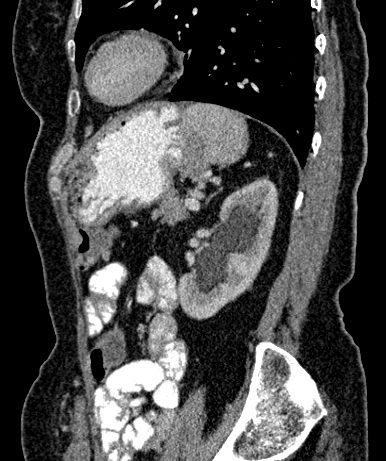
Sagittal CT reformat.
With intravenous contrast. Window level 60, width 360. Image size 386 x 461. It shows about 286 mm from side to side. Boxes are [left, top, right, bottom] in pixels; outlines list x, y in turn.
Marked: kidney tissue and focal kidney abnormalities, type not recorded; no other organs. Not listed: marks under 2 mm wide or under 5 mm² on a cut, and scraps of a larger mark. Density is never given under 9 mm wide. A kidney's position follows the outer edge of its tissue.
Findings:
Left kidney tissue: outline [261, 179, 268, 179, 274, 183, 278, 192, 278, 210, 276, 213, 276, 222, 271, 234, 270, 246, 268, 248, 264, 263, 259, 273, 250, 286, 241, 295, 231, 300, 215, 314, 206, 318, 196, 318, 188, 314, 186, 310, 180, 305, 179, 279, 184, 277, 187, 273, 196, 274, 196, 282, 201, 290, 208, 290, 213, 288, 216, 284, 222, 284, 224, 282, 225, 277, 229, 273, 231, 268, 231, 261, 241, 257, 246, 252, 256, 236, 259, 226, 255, 217, 257, 212, 255, 209, 239, 207, 228, 219, 220, 218, 220, 209, 225, 201, 235, 191, 251, 184, 254, 181, 258, 181].
No focal abnormality is marked in the left kidney on this image.